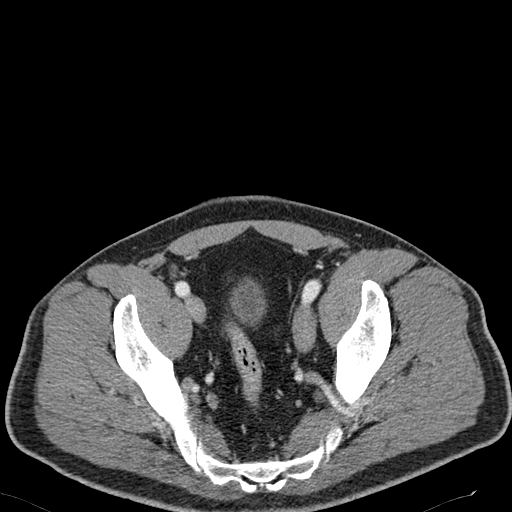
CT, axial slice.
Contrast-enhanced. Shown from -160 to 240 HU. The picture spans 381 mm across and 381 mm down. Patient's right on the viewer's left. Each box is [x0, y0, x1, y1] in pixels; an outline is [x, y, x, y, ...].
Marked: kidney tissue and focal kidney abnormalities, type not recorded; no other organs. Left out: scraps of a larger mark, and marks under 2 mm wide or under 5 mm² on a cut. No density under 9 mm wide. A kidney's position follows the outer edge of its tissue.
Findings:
This slice is about 15 cm below the level of the kidneys and shows no kidney.